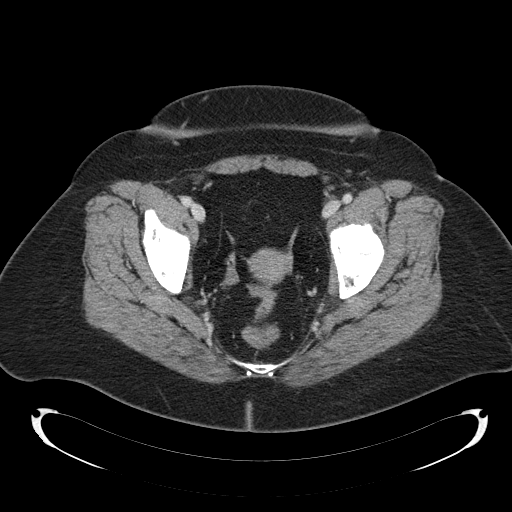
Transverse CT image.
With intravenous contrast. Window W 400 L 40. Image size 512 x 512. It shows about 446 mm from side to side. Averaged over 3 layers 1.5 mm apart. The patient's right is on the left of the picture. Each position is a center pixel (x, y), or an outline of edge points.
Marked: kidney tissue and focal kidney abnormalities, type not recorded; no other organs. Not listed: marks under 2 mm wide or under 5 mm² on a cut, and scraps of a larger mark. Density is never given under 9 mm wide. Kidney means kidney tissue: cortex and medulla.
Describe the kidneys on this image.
The slice lies below the level of the kidneys, by about 13 cm; no kidney tissue is cut.